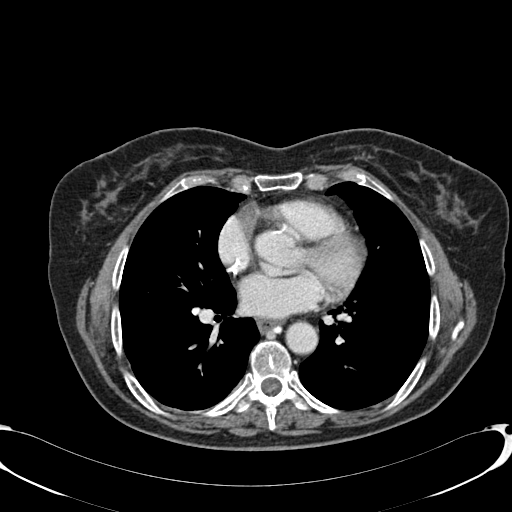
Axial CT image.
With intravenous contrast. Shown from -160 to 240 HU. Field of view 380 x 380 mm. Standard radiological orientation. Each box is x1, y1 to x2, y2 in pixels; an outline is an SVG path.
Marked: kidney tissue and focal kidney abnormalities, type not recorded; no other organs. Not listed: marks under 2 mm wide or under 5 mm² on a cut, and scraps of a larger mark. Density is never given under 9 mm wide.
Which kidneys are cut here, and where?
No kidney is on this slice, which lies about 11 cm above the level of the kidneys.
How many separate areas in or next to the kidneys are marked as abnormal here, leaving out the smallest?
None.